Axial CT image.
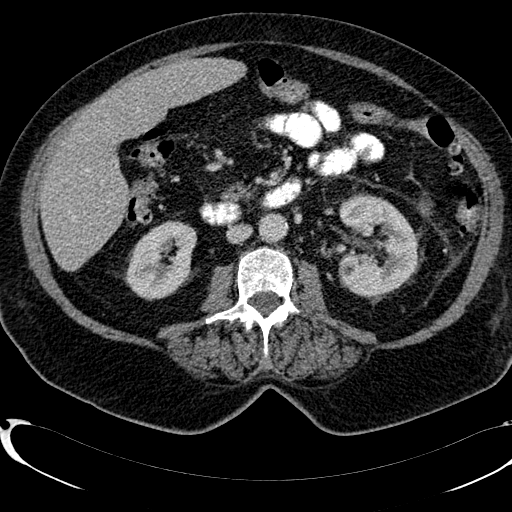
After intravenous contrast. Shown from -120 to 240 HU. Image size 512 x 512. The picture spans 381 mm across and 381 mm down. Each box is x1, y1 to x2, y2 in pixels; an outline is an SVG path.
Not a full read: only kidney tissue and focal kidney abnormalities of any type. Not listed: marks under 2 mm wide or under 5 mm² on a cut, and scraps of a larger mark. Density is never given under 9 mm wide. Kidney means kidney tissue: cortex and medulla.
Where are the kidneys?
Right kidney tissue: x1=124 y1=220 x2=199 y2=302; the slice crosses its lower third. The left renal parenchyma is at x1=337 y1=194 x2=420 y2=299.
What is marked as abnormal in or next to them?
Focal lesion of the left kidney, posteromedial part, 7 x 6 mm, at x1=343 y1=265 x2=355 y2=276.
No focal lesion is recorded in the right kidney on this cut.